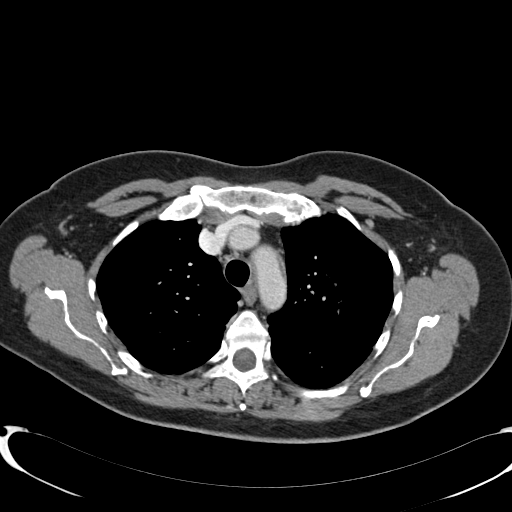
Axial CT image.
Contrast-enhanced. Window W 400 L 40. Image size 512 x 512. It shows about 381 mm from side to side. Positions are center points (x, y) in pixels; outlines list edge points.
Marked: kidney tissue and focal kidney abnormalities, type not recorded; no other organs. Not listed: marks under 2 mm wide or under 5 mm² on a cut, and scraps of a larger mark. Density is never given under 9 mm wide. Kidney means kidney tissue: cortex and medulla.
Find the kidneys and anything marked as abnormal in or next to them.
The slice lies above the level of the kidneys, by about 19 cm; no kidney tissue is cut.